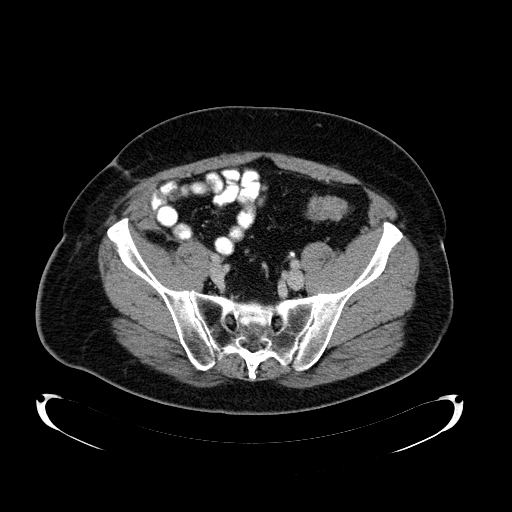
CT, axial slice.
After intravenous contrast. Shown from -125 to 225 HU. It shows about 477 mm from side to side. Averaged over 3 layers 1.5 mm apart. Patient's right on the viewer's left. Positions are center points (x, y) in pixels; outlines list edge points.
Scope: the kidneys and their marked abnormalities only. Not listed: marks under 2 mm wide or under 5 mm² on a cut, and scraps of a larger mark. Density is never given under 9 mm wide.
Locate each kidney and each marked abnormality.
No kidney is on this slice, which lies roughly 12 cm below the level of the kidneys.